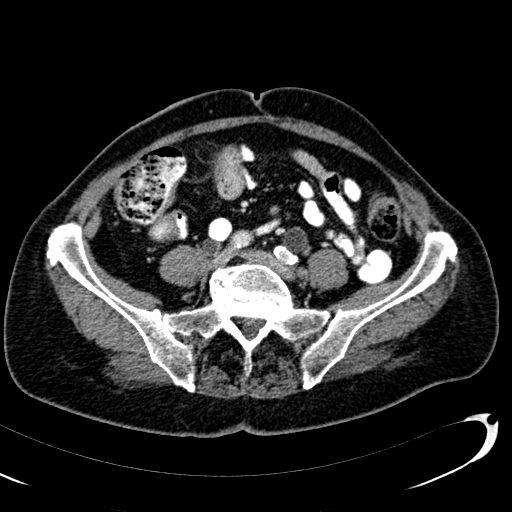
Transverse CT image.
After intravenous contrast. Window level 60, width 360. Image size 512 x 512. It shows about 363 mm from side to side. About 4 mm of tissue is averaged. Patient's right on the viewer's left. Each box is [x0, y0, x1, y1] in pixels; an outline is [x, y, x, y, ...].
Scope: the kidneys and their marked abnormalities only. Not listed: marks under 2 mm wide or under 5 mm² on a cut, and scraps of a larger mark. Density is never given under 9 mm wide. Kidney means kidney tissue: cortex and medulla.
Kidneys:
This slice is roughly 3 cm below the level of the kidneys and shows no kidney.